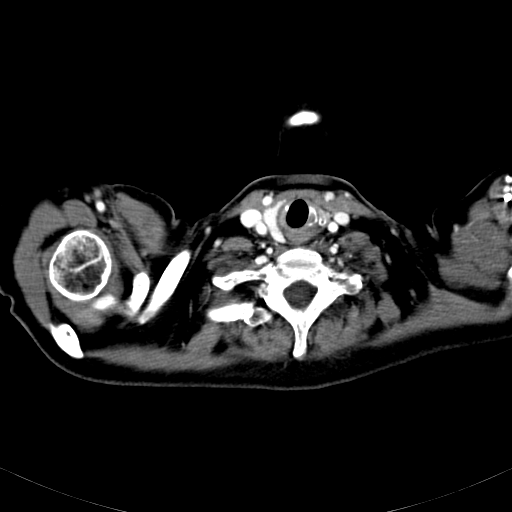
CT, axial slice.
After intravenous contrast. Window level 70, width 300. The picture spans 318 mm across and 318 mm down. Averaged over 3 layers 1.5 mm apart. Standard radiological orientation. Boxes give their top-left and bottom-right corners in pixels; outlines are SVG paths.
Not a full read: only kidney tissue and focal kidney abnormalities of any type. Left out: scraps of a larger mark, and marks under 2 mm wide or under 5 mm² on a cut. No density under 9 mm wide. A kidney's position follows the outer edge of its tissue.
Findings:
This slice is roughly 25 cm above the level of the kidneys and shows no kidney.